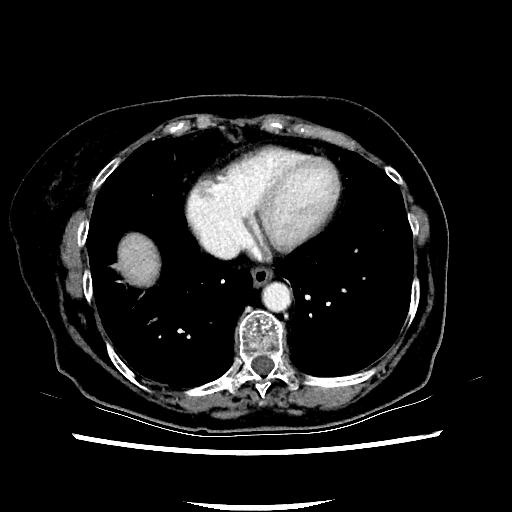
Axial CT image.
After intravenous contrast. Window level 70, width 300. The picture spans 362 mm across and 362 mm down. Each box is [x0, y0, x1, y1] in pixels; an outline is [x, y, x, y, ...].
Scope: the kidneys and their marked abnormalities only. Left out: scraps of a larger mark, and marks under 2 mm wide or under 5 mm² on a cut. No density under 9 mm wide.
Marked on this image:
No kidney is on this slice, which lies about 8 cm above the level of the kidneys.